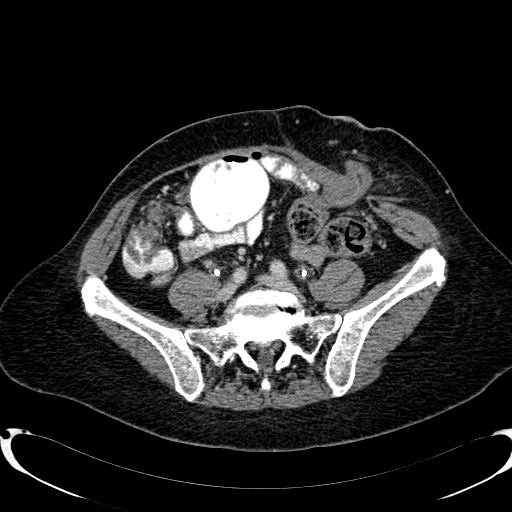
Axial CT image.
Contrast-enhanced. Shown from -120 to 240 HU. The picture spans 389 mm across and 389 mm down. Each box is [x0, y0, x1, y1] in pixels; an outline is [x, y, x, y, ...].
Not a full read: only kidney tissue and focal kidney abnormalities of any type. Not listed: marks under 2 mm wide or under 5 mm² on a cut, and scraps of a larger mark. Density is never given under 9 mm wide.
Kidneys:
This slice is about 7 cm below the level of the kidneys and shows no kidney.